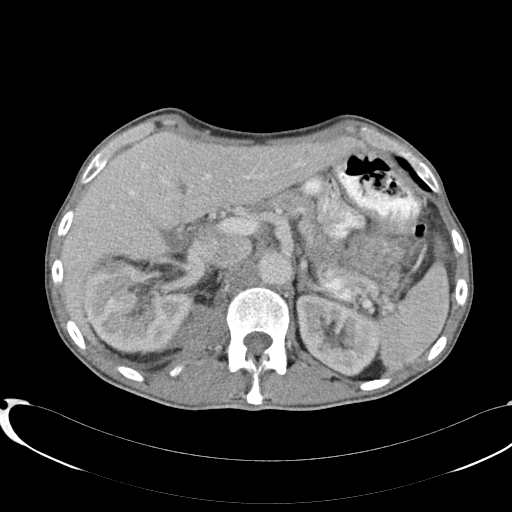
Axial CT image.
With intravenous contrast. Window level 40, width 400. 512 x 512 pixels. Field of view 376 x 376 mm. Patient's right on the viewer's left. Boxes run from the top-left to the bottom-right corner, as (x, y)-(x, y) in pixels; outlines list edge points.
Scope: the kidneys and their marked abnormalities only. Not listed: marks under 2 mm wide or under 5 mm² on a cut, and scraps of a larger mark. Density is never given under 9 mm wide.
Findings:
Right kidney tissue: outline (107, 260) (124, 261) (129, 266) (132, 266) (136, 270) (143, 272) (141, 278) (132, 287) (133, 290) (139, 291) (141, 306) (138, 313) (141, 316) (152, 320) (158, 315) (160, 315) (163, 309) (163, 304) (165, 303) (166, 298) (169, 295) (185, 294) (193, 298) (193, 303) (196, 305) (195, 309) (189, 316) (187, 323) (184, 324) (184, 328) (180, 332) (180, 335) (176, 337) (173, 345) (169, 349) (160, 351) (159, 353) (124, 351) (118, 349) (117, 347) (112, 347) (101, 341) (94, 332) (92, 326) (93, 325) (87, 319) (86, 305) (84, 304) (83, 298) (86, 294) (87, 282) (95, 273) (97, 267). Left kidney tissue: outline (302, 295) (316, 295) (328, 301) (335, 302) (336, 304) (342, 305) (351, 311) (358, 312) (375, 323) (378, 330) (378, 347) (375, 357) (373, 361) (357, 375) (348, 376) (329, 368) (314, 357) (306, 349) (300, 334) (297, 310) (297, 301), cut through its upper pole.
No focal abnormality is recorded in the left kidney on this cut.